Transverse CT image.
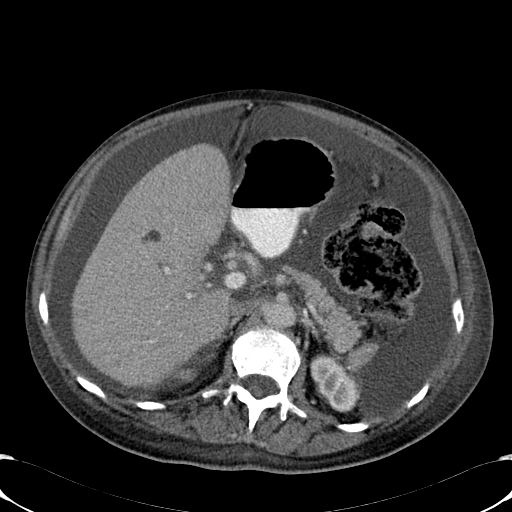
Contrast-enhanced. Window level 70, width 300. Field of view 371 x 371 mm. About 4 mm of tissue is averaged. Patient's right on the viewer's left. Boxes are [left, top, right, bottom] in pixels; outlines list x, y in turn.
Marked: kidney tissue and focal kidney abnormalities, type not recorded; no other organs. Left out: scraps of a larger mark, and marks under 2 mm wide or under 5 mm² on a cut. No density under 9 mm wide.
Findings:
Right kidney [175, 366, 197, 383]. Left kidney [310, 356, 357, 413], cut through its upper third.
No focal lesion is recorded in either kidney on this cut.